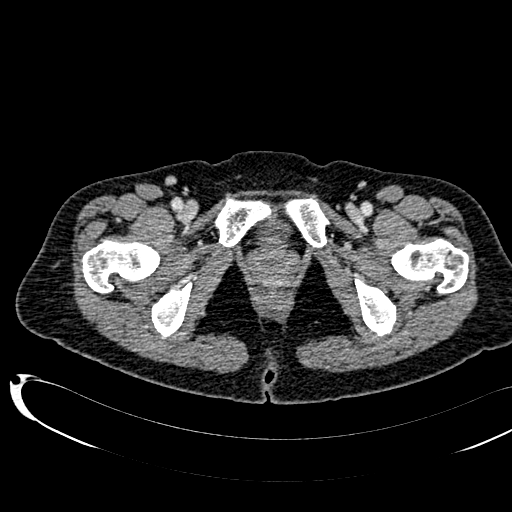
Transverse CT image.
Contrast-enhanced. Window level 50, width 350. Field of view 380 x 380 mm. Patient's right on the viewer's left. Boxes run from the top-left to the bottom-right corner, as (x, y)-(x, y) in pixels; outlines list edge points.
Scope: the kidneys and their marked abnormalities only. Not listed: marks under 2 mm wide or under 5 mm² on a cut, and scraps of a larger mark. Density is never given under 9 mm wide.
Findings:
The slice lies below the level of the kidneys, by roughly 19 cm; no kidney tissue is cut.